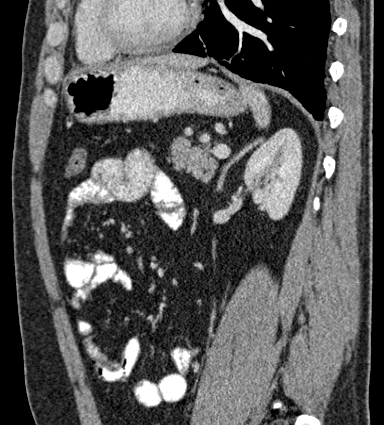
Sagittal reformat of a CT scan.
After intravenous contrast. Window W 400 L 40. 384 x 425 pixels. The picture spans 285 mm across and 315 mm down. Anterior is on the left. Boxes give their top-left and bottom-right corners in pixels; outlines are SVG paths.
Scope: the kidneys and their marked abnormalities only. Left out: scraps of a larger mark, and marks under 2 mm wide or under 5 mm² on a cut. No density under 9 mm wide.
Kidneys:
The left renal parenchyma is at x1=242 y1=126 x2=303 y2=221.
No lesion is recorded in the left kidney on this cut.